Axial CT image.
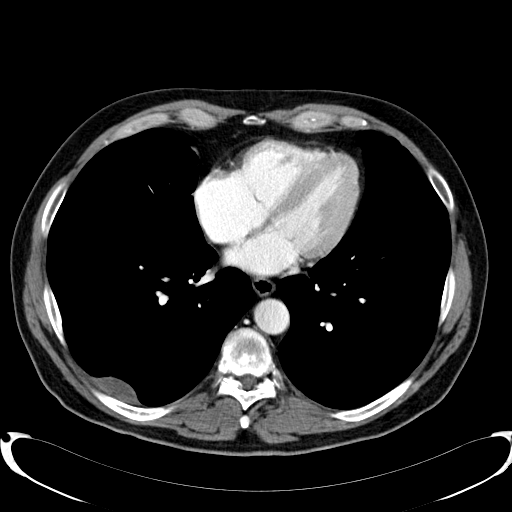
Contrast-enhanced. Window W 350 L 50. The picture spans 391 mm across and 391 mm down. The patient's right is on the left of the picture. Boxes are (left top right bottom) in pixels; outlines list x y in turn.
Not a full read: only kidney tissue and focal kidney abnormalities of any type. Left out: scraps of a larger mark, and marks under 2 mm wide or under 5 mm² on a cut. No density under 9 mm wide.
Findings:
This slice is about 12 cm above the level of the kidney and shows no kidney.